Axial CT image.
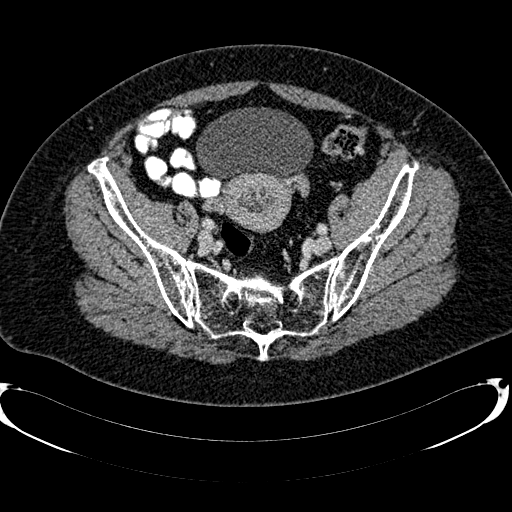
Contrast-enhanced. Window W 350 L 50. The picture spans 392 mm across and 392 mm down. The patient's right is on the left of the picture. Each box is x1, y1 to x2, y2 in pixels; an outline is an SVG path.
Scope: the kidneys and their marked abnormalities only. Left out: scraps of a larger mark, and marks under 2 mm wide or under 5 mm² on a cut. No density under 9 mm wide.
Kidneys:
No kidney is on this slice, which lies roughly 9 cm below the level of the kidneys.